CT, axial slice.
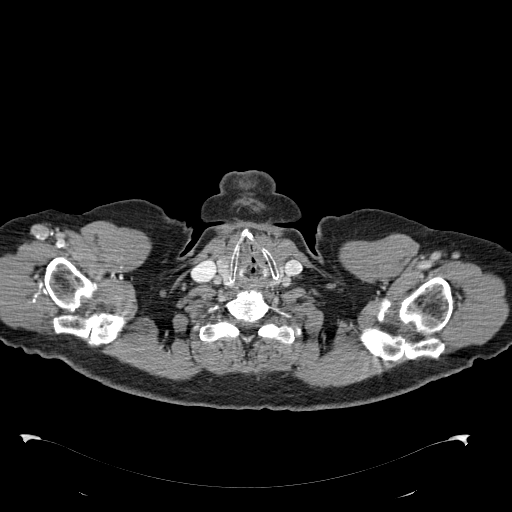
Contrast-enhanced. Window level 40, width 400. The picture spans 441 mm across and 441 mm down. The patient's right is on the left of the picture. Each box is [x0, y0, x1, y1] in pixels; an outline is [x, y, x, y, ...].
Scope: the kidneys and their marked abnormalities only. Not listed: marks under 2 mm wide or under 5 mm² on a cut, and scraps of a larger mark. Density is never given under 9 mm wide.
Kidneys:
The slice lies above the level of the kidneys, by about 26 cm; no kidney tissue is cut.